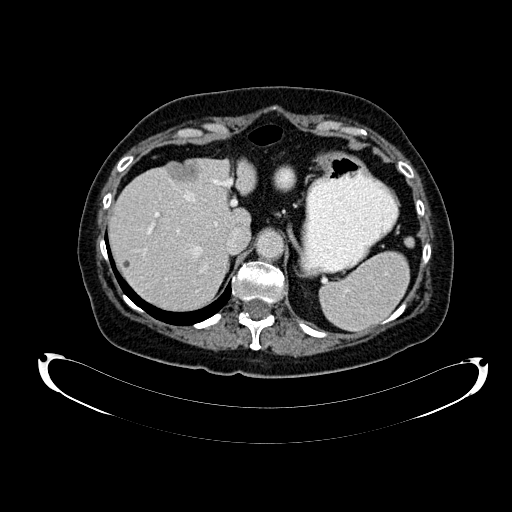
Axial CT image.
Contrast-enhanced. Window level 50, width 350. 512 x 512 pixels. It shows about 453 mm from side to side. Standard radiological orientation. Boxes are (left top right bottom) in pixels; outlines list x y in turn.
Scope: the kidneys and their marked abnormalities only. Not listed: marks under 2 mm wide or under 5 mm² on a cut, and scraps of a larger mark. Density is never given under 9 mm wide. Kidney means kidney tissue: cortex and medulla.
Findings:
This slice is less than 3 cm above the level of the kidneys and shows no kidney.